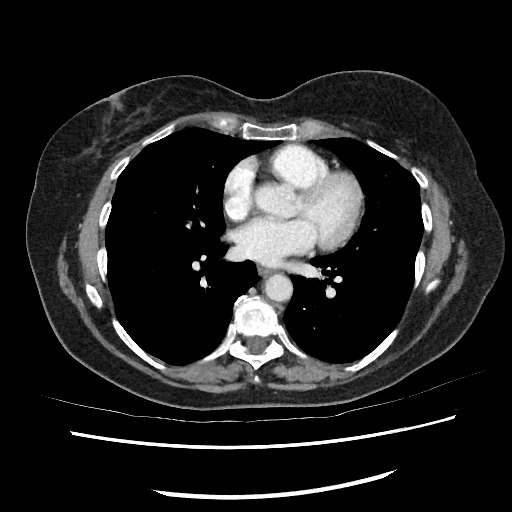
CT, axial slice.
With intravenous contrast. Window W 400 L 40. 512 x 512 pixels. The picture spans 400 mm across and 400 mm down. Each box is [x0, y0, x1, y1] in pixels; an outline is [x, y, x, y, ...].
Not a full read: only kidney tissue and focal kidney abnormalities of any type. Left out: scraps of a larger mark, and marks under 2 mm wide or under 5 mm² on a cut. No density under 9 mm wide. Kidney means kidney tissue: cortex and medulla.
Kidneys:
No kidney is on this slice, which lies about 9 cm above the level of the kidneys.